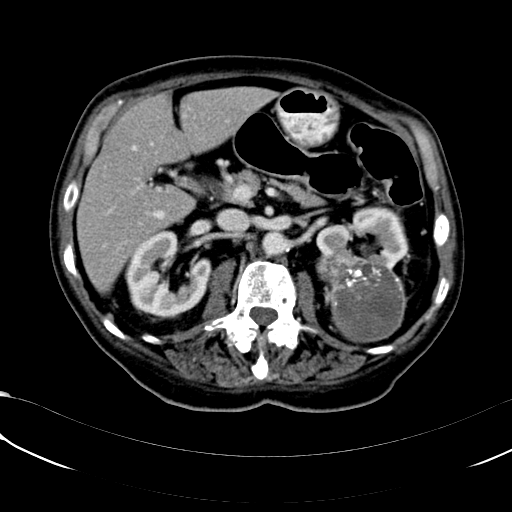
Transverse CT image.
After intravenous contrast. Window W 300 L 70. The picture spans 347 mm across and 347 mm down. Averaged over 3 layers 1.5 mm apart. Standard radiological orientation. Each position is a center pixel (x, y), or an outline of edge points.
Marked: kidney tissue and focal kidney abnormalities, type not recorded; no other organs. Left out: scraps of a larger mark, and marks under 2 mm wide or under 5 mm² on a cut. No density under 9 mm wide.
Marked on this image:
Right kidney tissue: outline (159, 232) (173, 232) (176, 235) (177, 252) (171, 260) (159, 260) (156, 261) (153, 265) (152, 269) (159, 274) (159, 285) (167, 285) (169, 291) (176, 292) (179, 290) (180, 286) (187, 281) (186, 274) (192, 269) (193, 264) (201, 260) (208, 260) (210, 261) (211, 266) (210, 276) (208, 277) (207, 288) (205, 289) (204, 295) (202, 296) (198, 304) (194, 305) (192, 308) (184, 311) (183, 313) (167, 317) (156, 316) (155, 314) (146, 314) (144, 311) (136, 308) (136, 306) (131, 301) (130, 289) (128, 288) (127, 282) (128, 264) (130, 263) (137, 246) (139, 246) (140, 243) (144, 242) (146, 239) (150, 238) (151, 236), cut through its middle third. Left kidney tissue: outline (364, 209) (385, 209) (393, 212) (398, 217) (403, 226) (408, 249) (405, 256) (395, 265) (392, 272) (383, 264) (378, 262) (350, 262) (332, 255) (322, 255) (320, 249) (318, 248) (317, 237) (318, 235) (320, 235) (321, 232) (328, 229) (329, 227) (346, 226) (345, 228) (351, 234) (348, 246) (355, 257) (369, 257) (369, 256) (365, 256) (376, 254) (376, 252) (379, 250) (379, 248) (376, 246) (374, 239) (371, 236) (377, 236) (357, 235) (354, 231) (355, 215) (357, 212).
[{"finding": "abnormality", "kidney": "left", "size": "71 by 54 mm", "density": "about 50 HU inside, lower than the kidney tissue beside it (about 90 HU), partly over 300 HU", "location": "outline (323, 255) (333, 255) (351, 262) (379, 262) (384, 264) (389, 270) (394, 273) (402, 282) (406, 294) (405, 313) (399, 328) (387, 338) (373, 342) (357, 342) (345, 337) (336, 328) (333, 320) (332, 285) (329, 282) (323, 280) (317, 273) (318, 260)"}]
No focal abnormality is marked in the right kidney on this image.